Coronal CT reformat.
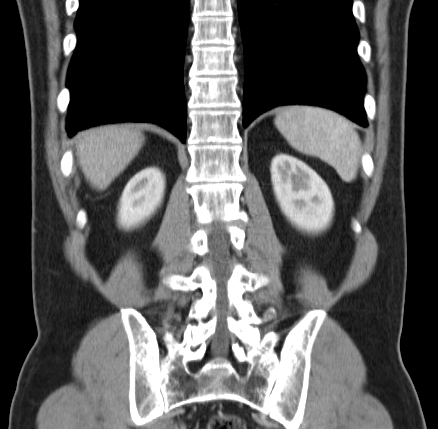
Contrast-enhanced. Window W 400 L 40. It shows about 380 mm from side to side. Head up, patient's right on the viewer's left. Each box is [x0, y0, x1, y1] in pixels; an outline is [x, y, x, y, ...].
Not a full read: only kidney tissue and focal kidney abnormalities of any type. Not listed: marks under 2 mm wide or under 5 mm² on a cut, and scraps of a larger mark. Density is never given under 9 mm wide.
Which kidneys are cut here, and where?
The right renal parenchyma is at [116, 165, 167, 230]. Left kidney tissue: [269, 152, 336, 234].
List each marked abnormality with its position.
No focal lesion is recorded in either kidney on this cut.